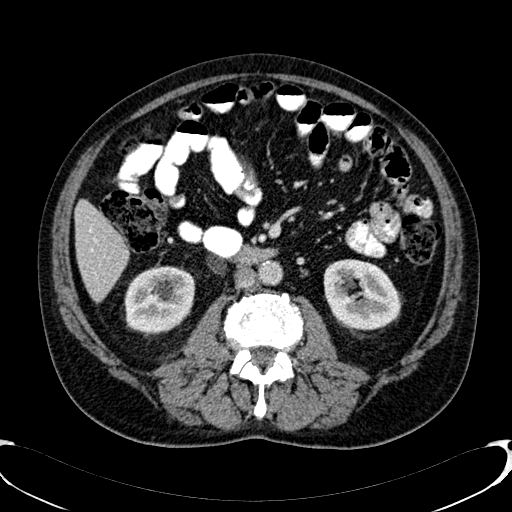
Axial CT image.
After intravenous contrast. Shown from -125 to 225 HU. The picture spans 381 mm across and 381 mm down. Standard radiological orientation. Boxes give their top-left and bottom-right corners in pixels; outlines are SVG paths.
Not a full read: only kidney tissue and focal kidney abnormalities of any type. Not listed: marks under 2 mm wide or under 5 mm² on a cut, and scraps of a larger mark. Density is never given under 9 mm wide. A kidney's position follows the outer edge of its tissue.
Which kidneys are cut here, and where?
Right kidney tissue: outline M168 266L179 267L180 269L187 271L194 280V301L192 302L189 313L179 325L170 329L169 331L159 333H146L130 328L128 321L126 320L125 306V297L129 285L132 283L134 278H136L144 271L154 269L155 267Z. Left kidney tissue: outline M347 259L371 263L372 265L379 267L385 274H387L392 284L394 285L396 291L398 292L400 303L402 304L400 307L399 316L386 327L376 329H355L341 323L339 319L333 314L331 306L328 304L327 298L325 297V270L333 262H338Z.
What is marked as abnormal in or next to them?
No lesion is recorded in either kidney on this cut.